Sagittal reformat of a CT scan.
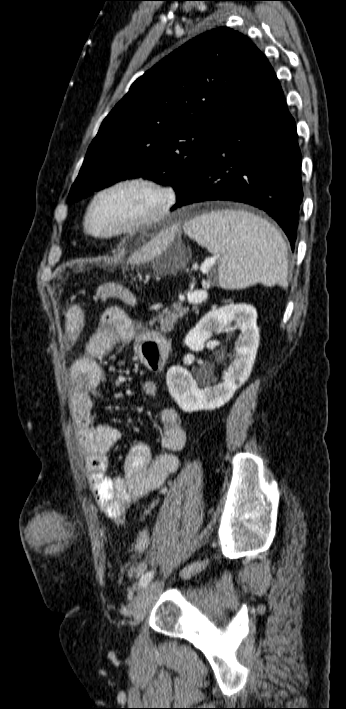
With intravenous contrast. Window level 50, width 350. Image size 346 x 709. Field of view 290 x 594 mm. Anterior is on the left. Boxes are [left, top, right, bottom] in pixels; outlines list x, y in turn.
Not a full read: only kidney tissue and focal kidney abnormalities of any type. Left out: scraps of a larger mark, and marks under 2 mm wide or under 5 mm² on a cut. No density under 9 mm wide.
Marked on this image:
Left kidney tissue: outline [228, 303, 246, 303, 252, 306, 257, 314, 257, 325, 259, 328, 259, 344, 251, 374, 245, 383, 235, 393, 232, 399, 220, 408, 216, 410, 197, 410, 195, 412, 186, 412, 184, 410, 181, 410, 176, 402, 172, 399, 166, 385, 167, 371, 170, 367, 174, 365, 185, 367, 190, 372, 192, 379, 200, 388, 206, 388, 212, 387, 222, 380, 223, 374, 228, 369, 229, 365, 235, 357, 235, 342, 240, 334, 240, 330, 232, 324, 228, 324, 224, 327, 222, 331, 217, 331, 213, 333, 208, 342, 205, 343, 204, 349, 200, 351, 193, 351, 184, 345, 184, 338, 187, 333, 191, 328, 193, 328, 196, 325, 197, 322, 206, 313, 212, 308, 217, 308].
Marked area at the sinus of the left kidney, outline [218, 347, 226, 347, 227, 349, 225, 351, 226, 354, 223, 356, 227, 358, 225, 361, 228, 363, 219, 363, 216, 365, 214, 367, 216, 370, 212, 371, 211, 373, 217, 375, 216, 377, 217, 381, 214, 383, 215, 383, 214, 385, 211, 385, 209, 387, 201, 387, 200, 385, 201, 385, 198, 381, 199, 381, 196, 379, 197, 378, 195, 376, 195, 372, 201, 369, 200, 367, 202, 365, 200, 363, 198, 362, 204, 362, 207, 358, 210, 357, 211, 351, 215, 351]; like every area marked in the sinus, possibly part of the collecting system rather than a lesion; attenuation near 0 HU, hypodense to the adjacent parenchyma (105 HU). Marked area at the sinus of the left kidney, at point (230, 338); marked on only a few slices. The left kidney has an abnormality of 5 x 5 mm, posterior part, at [233, 379, 241, 386].
Summary: three marked areas.